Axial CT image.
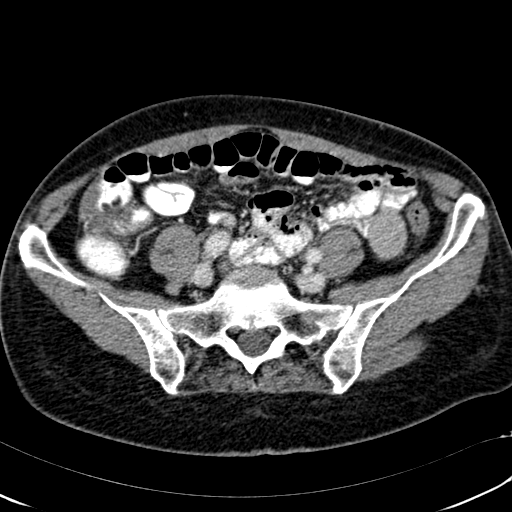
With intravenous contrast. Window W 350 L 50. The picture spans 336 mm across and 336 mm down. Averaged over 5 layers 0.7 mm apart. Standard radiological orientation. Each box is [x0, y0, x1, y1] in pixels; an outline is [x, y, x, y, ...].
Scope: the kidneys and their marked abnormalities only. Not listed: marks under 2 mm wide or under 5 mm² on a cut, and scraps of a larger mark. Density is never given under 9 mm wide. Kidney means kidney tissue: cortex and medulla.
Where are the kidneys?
No kidney is on this slice, which lies roughly 6 cm below the level of the kidneys.
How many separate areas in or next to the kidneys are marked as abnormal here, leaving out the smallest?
None.